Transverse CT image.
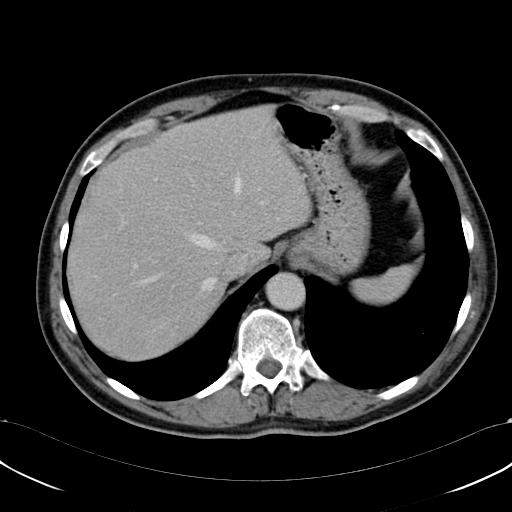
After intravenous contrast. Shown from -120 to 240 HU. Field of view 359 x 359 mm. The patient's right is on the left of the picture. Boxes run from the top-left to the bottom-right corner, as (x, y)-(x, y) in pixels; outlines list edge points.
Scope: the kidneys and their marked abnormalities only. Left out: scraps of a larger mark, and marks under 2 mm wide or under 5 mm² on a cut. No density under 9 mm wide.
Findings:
This slice is about 5 cm above the level of the kidneys and shows no kidney.